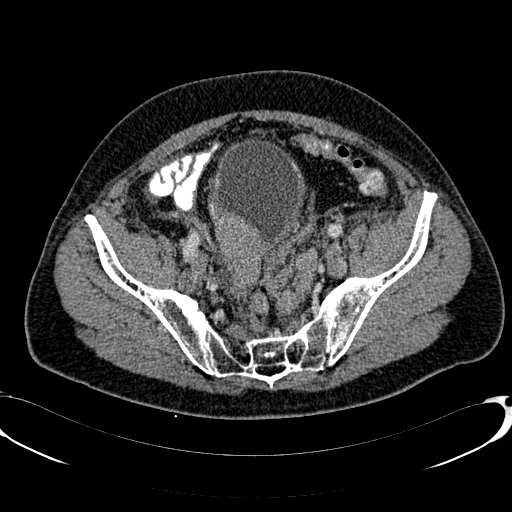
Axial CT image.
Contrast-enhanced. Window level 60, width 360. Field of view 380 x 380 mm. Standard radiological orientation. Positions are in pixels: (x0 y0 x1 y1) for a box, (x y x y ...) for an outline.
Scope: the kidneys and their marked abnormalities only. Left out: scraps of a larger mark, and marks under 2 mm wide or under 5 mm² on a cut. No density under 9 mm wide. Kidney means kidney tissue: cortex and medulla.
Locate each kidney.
The slice lies below the level of the kidneys, by roughly 10 cm; no kidney tissue is cut.
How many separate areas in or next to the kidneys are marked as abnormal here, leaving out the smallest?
None.